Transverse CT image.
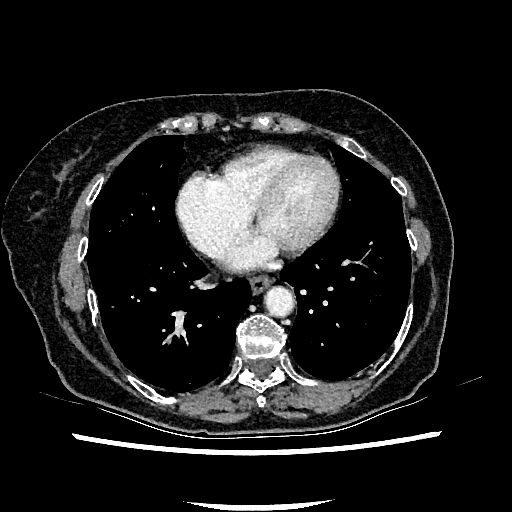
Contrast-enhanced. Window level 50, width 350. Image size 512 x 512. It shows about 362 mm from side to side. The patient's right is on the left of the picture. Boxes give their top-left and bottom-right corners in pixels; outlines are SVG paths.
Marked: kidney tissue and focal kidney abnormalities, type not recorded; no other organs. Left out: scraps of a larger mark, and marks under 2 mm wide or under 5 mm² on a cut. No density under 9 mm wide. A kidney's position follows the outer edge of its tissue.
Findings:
No kidney is on this slice, which lies roughly 9 cm above the level of the kidneys.